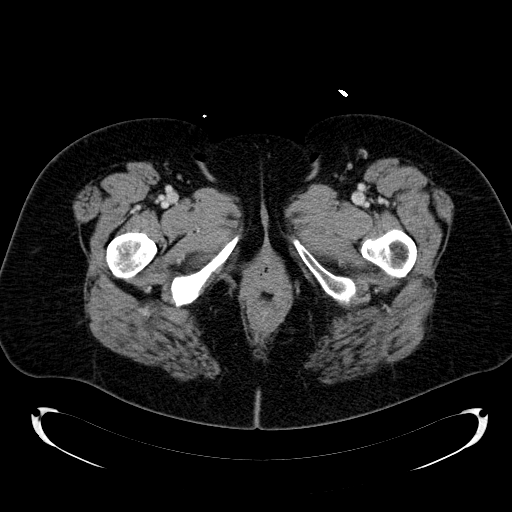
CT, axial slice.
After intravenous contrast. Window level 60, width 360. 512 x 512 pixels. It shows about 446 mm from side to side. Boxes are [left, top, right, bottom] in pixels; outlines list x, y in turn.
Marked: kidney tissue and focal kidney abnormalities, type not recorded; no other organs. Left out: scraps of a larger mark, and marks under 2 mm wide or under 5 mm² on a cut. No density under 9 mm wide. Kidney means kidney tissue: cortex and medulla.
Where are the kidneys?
The slice lies below the level of the kidneys, by about 21 cm; no kidney tissue is cut.
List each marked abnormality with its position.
None.